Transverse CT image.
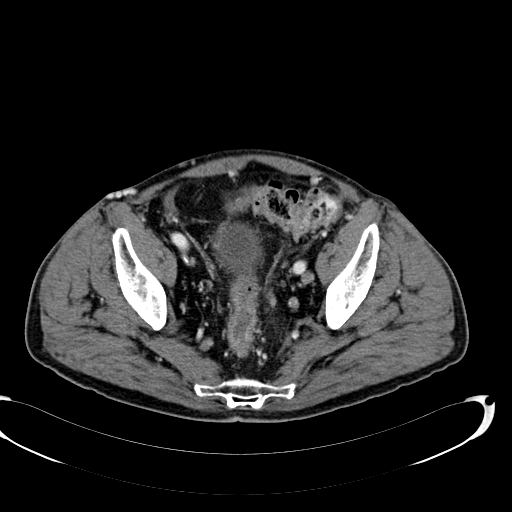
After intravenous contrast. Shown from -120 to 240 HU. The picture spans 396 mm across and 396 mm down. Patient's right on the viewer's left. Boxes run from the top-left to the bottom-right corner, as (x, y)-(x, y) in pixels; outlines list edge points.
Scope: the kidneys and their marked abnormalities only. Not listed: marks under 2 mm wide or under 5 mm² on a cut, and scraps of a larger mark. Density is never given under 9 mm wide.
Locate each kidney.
No kidney is on this slice, which lies roughly 12 cm below the level of the kidney.
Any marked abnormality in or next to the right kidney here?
No.
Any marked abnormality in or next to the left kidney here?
No.